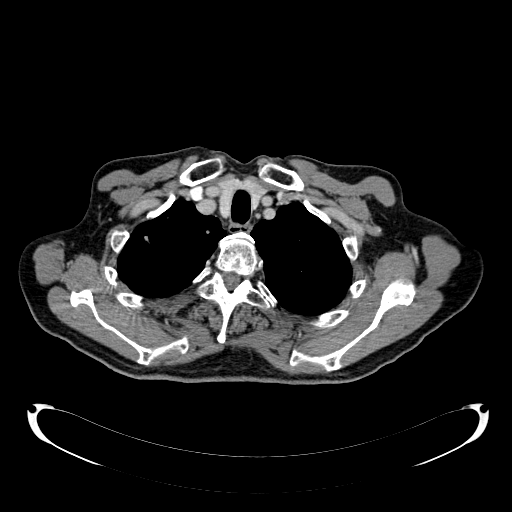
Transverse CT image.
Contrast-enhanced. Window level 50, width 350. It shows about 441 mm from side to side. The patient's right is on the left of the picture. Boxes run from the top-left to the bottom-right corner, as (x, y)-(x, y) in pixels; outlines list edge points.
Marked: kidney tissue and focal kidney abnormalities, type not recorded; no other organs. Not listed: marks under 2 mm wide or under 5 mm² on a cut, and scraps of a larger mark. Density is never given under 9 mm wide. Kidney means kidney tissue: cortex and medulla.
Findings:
The slice lies above the level of the kidneys, by roughly 23 cm; no kidney tissue is cut.